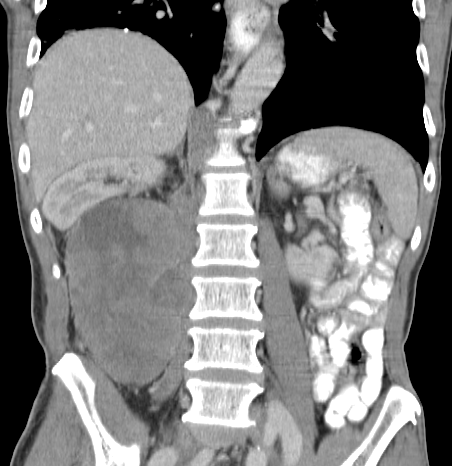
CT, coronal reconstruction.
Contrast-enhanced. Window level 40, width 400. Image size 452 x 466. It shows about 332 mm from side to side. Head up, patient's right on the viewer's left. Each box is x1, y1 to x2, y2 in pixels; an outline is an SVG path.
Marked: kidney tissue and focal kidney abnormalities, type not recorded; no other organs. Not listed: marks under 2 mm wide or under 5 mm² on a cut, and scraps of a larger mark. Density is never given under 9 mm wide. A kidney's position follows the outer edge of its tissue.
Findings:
The right renal parenchyma is at x1=40 y1=152 x2=167 y2=231. Left kidney tissue: in three parts, x1=268 y1=178 x2=288 y2=195, outline M289 247L300 248L305 251H314L316 249H330L334 251L336 255L333 264L329 268L322 272L310 274L301 285L290 276L285 254L286 250Z and x1=325 y1=206 x2=342 y2=223.
The left kidney shows no marked focal lesion here.